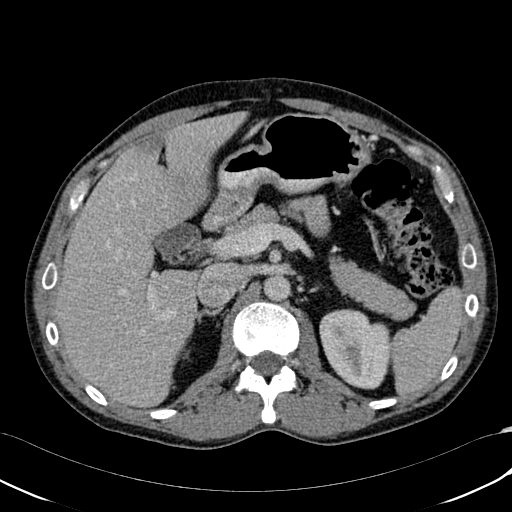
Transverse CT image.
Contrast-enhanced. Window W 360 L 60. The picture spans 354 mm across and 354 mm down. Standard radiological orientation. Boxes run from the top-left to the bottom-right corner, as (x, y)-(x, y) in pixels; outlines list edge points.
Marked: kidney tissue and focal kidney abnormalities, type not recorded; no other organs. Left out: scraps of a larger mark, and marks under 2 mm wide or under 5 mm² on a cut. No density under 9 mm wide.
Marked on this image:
The right kidney ends at about this level. Left kidney tissue: outline (340, 311) (353, 311) (364, 315) (371, 327) (378, 325) (384, 326) (387, 332) (388, 359) (383, 378) (377, 384) (379, 387) (376, 387) (375, 389) (353, 387) (351, 384) (353, 383) (352, 383) (345, 379) (336, 371) (323, 347) (320, 333) (320, 324) (326, 316), at the level of its upper third.
No focal abnormality is marked in the left kidney on this image.